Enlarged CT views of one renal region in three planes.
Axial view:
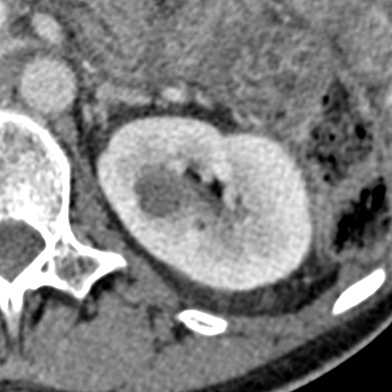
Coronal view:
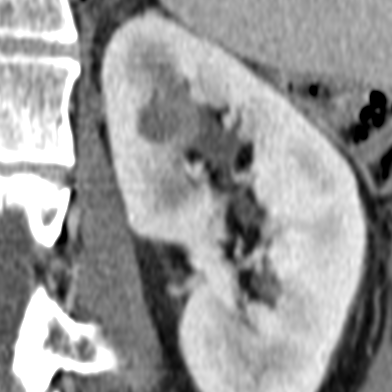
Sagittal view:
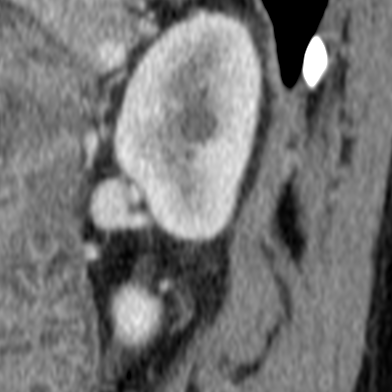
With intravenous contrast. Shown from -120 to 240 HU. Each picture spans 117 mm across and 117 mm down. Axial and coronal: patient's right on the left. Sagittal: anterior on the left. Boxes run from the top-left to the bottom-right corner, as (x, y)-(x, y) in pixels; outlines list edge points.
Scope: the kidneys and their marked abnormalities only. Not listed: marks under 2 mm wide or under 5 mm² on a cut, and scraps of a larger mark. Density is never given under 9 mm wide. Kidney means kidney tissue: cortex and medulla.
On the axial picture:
Left kidney (95, 116)-(312, 294), at the level of its upper pole.
15 x 11 mm focal lesion of the left kidney, medial part, at (132, 176)-(183, 220); average density 35 HU, hypodense to the adjacent parenchyma (130 HU).
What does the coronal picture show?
Left kidney tissue: (98, 10)-(370, 391).
13 x 13 mm focal lesion of the left kidney, medial upper pole, at (134, 96)-(182, 145).
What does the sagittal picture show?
Left kidney tissue: in two parts, outline (205, 12) (220, 12) (238, 19) (253, 52) (259, 78) (259, 88) (257, 91) (253, 127) (249, 136) (249, 157) (245, 162) (244, 177) (239, 193) (225, 221) (209, 239) (179, 239) (157, 217) (147, 192) (130, 177) (123, 167) (114, 146) (114, 135) (119, 123) (120, 108) (127, 96) (130, 80) (136, 69) (141, 65) (149, 49) (161, 38) (173, 32) (179, 24) (195, 17) (199, 13) and outline (125, 286) (139, 286) (142, 292) (147, 295) (157, 307) (154, 331) (142, 340) (134, 341) (128, 339) (122, 333) (117, 323) (117, 297).
The left kidney has a focal lesion of 14 x 12 mm, upper pole, at (175, 96)-(220, 145).
The focal lesion at (132, 176)-(183, 220) (axial), (134, 96)-(182, 145) (coronal) and (175, 96)-(220, 145) (sagittal) is one and the same: left kidney, medial upper pole, 14 x 12 x 13 mm (transverse x AP x craniocaudal).